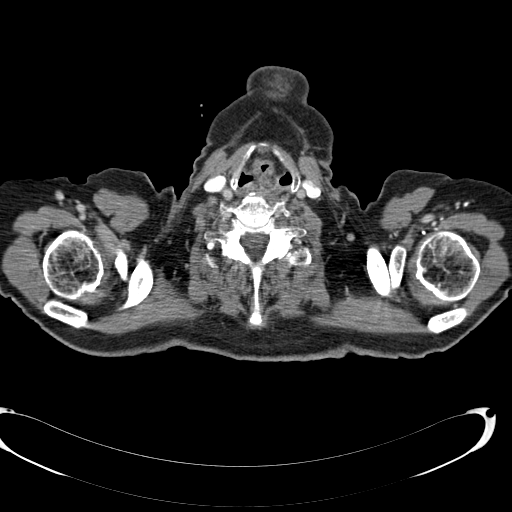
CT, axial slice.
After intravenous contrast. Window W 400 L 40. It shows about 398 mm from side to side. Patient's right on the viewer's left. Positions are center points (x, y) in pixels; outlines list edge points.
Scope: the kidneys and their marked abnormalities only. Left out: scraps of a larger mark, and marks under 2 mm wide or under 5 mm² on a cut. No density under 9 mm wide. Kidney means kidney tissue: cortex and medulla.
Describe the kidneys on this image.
The slice lies above the level of the kidneys, by roughly 27 cm; no kidney tissue is cut.